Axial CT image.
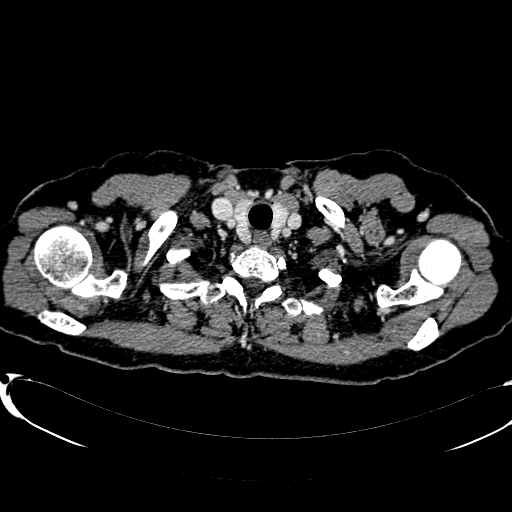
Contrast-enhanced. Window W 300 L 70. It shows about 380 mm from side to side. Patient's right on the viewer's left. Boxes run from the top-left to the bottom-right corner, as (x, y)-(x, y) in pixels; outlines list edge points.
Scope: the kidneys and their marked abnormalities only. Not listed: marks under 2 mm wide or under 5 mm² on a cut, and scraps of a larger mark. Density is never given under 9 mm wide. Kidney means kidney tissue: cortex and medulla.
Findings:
This slice is roughly 29 cm above the level of the kidneys and shows no kidney.